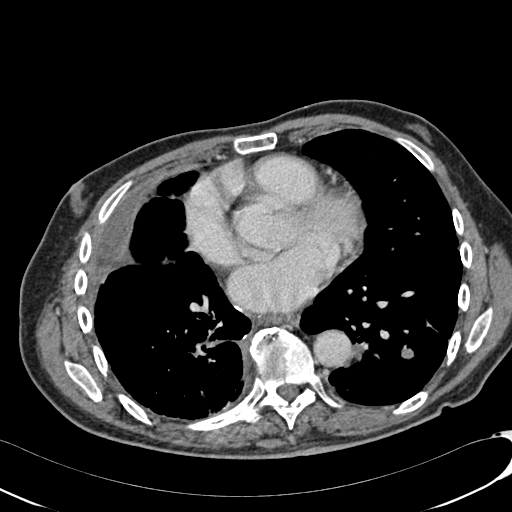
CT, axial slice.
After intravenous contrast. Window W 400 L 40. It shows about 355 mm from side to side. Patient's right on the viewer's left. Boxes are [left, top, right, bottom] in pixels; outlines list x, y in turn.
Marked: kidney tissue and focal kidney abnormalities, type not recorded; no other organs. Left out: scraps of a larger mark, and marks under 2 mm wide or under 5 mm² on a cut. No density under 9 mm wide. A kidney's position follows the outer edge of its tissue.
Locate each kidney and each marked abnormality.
This slice is roughly 9 cm above the level of the kidneys and shows no kidney.